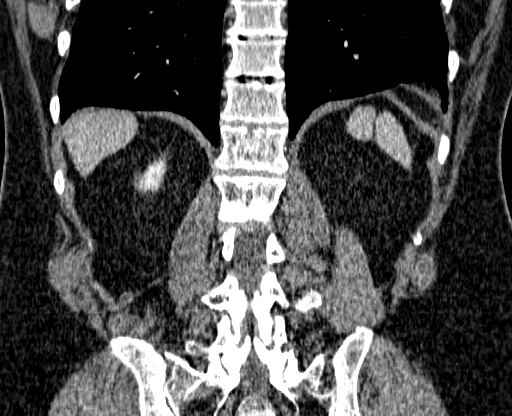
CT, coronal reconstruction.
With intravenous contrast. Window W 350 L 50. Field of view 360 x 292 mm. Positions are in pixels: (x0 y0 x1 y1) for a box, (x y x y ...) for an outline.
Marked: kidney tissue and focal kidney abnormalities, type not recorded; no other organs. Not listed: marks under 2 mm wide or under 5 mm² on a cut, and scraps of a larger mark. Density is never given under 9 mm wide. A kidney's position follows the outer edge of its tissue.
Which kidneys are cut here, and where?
Right kidney tissue: (135 157 167 196). No left kidney on this image.
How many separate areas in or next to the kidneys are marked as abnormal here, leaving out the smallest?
None to list on this cut.